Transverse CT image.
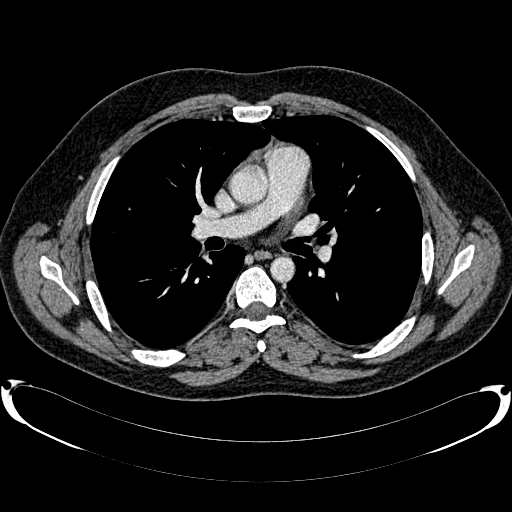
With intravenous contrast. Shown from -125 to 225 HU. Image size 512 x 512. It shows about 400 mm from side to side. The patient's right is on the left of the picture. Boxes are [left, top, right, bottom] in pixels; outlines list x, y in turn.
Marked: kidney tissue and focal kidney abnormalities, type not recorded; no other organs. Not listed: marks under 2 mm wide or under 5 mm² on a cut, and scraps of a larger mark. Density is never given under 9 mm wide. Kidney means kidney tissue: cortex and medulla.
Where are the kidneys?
The slice lies above the level of the kidneys, by roughly 16 cm; no kidney tissue is cut.
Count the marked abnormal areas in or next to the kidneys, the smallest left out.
None.